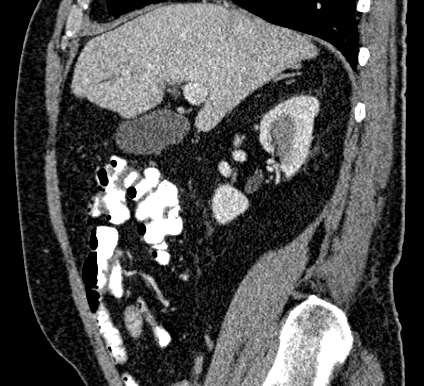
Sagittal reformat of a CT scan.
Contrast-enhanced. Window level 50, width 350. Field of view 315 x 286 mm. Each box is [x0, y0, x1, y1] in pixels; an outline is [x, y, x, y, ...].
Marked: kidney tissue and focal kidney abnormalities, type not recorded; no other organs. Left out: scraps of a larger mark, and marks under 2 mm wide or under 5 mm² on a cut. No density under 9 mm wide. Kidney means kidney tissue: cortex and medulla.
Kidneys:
Right kidney tissue: in two parts, outline [225, 183, 229, 183, 245, 195, 248, 201, 248, 209, 241, 216, 239, 216, 225, 225, 221, 225, 215, 219, 213, 209, 211, 205, 213, 203, 214, 192, 219, 186] and outline [297, 95, 309, 95, 314, 97, 318, 101, 319, 110, 318, 115, 315, 117, 314, 121, 314, 131, 312, 133, 310, 153, 308, 155, 306, 162, 295, 175, 286, 177, 280, 169, 279, 149, 276, 146, 272, 151, 264, 149, 260, 141, 260, 124, 261, 120, 270, 110, 275, 108, 284, 100, 287, 100].
No lesion is recorded in the right kidney on this cut.